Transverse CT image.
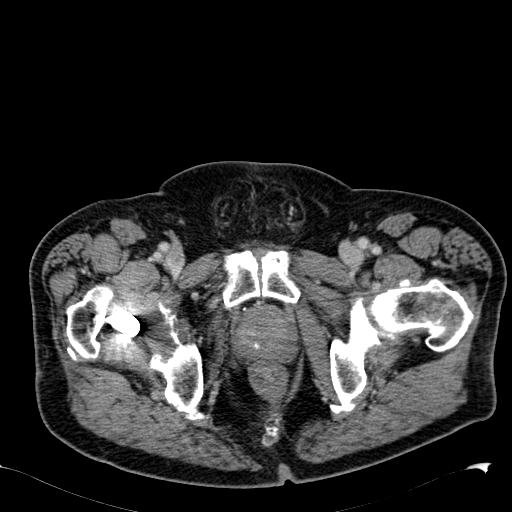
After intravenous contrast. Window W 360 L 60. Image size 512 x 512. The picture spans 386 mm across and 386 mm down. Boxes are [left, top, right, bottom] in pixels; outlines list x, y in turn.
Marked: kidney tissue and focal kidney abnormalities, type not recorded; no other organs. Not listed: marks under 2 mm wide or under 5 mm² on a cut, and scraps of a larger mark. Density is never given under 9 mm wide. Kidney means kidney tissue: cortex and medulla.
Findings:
This slice is roughly 17 cm below the level of the kidney and shows no kidney.